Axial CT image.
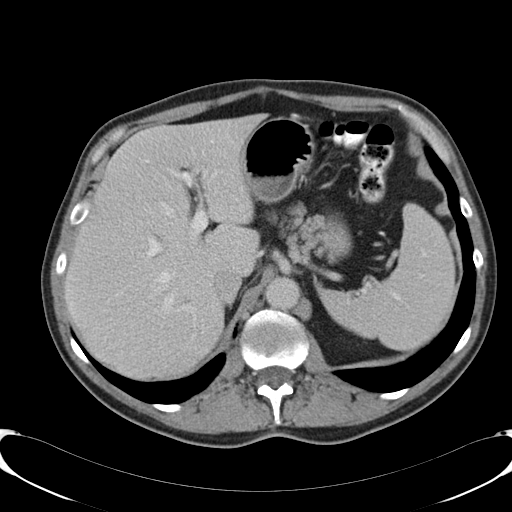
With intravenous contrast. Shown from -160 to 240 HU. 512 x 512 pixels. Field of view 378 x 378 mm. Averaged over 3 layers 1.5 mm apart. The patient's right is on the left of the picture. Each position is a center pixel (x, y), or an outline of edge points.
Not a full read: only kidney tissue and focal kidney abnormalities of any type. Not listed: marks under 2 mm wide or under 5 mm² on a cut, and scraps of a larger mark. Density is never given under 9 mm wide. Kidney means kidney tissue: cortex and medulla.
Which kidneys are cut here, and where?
The slice lies above the level of the kidney, by less than 3 cm; no kidney tissue is cut.
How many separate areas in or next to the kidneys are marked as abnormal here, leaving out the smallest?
None.